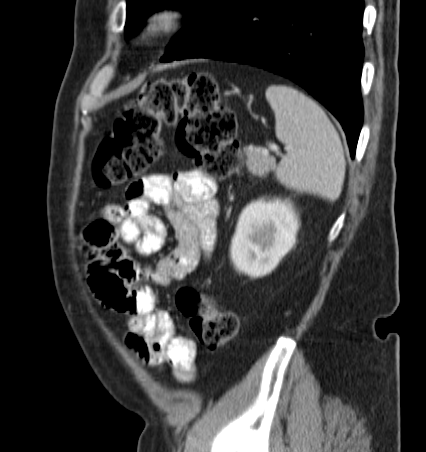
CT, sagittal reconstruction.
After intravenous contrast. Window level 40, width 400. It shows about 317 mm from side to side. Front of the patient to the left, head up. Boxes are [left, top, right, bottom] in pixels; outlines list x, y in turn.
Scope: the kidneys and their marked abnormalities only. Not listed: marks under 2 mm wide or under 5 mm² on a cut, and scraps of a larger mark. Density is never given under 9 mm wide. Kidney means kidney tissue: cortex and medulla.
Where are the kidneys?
The left renal parenchyma is at [228, 197, 301, 280].
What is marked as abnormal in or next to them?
The left kidney shows no marked focal lesion here.